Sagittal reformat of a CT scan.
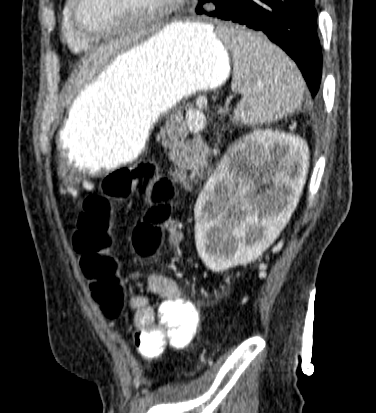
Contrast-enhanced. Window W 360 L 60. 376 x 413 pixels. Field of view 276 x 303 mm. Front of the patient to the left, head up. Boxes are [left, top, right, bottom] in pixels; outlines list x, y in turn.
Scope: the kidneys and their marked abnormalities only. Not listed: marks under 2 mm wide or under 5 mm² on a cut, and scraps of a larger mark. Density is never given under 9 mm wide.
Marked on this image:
Left kidney tissue: [193, 129, 311, 272].
The left kidney shows no marked focal abnormality here.